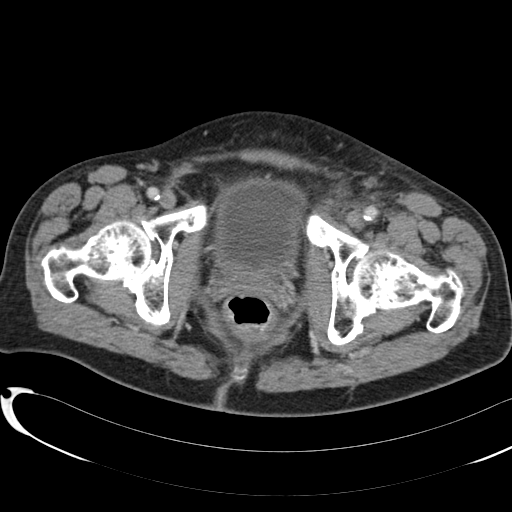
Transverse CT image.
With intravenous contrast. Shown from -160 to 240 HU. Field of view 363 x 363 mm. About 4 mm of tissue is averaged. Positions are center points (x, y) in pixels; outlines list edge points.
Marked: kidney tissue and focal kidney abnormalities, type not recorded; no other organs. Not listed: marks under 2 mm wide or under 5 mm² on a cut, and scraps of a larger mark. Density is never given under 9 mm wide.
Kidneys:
The slice lies below the level of the kidneys, by about 13 cm; no kidney tissue is cut.